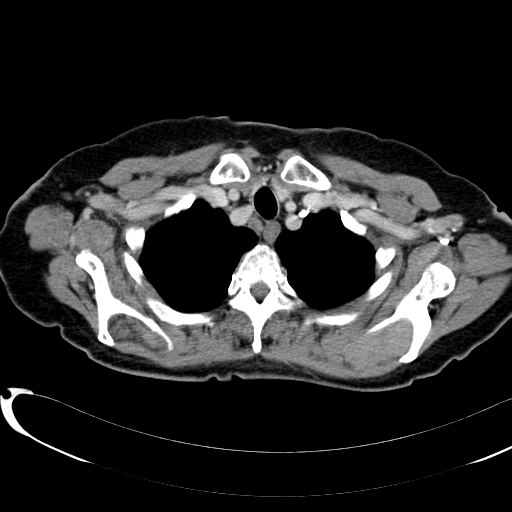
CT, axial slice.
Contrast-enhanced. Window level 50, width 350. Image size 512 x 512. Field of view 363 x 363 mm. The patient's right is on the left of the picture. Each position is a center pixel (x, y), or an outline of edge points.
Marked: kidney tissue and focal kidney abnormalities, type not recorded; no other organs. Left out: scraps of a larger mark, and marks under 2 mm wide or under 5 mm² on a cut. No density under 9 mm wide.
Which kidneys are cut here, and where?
This slice is roughly 23 cm above the level of the kidneys and shows no kidney.
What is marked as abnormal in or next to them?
None.